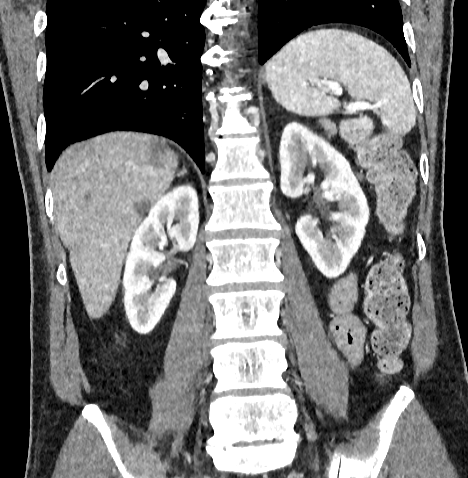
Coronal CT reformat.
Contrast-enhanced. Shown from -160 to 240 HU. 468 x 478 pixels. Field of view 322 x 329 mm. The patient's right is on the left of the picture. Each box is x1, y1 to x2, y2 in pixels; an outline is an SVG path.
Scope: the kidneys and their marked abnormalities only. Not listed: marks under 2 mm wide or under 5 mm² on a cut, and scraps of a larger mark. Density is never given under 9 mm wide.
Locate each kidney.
Right kidney tissue: outline M181 186H191L194 188L197 194L199 203V224L195 244L188 252H178L175 250V242L171 237H168L166 245L160 243L156 248L157 258L153 262L154 266L150 274V278L153 281L152 289H156L162 277L175 280L176 290L166 310L153 331L149 334H140L136 332L130 325L127 315L125 313V264L127 262L128 254L131 249L134 234L140 223L149 214L151 208L157 200L171 192L175 188Z. Left kidney tissue: outline M291 122H298L303 124L313 133L330 143L338 152L343 155V157L349 163L350 168L355 175L360 188L365 196L366 202L368 204L369 217L366 223L365 233L360 242V245L343 273L333 279H328L315 266L312 262L310 255L301 244L295 230L299 217L306 215L317 219V224L320 230L325 235L327 234L328 230L336 225V223L332 219V216L339 212L340 210L337 203L332 198L327 197V190L330 185L324 181L323 172L315 166L311 165L305 171L306 187L304 189V192L298 198L291 199L282 192L281 142L283 129L288 123Z.
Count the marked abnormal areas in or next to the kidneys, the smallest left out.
None to list on this cut.
No abnormality is recorded in the right kidney on this cut.